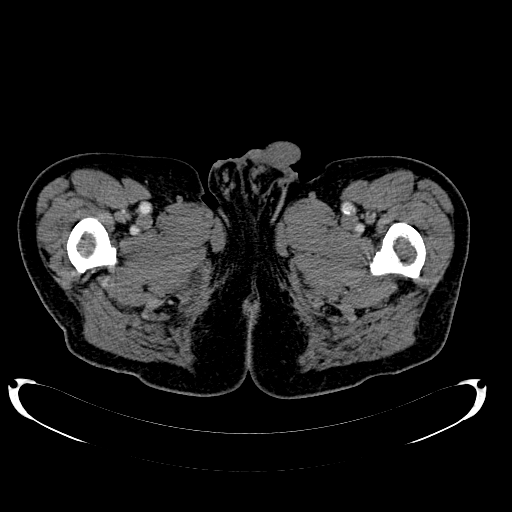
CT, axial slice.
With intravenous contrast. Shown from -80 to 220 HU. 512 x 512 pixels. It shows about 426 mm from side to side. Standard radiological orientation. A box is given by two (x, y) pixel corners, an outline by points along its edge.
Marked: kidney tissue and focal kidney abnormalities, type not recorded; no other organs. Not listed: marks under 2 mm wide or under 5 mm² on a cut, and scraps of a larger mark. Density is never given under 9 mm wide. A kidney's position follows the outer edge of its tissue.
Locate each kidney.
The slice lies below the level of the kidneys, by about 24 cm; no kidney tissue is cut.
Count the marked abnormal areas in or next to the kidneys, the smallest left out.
None.